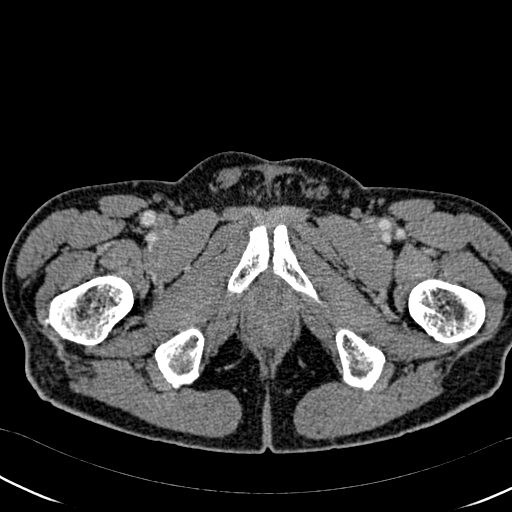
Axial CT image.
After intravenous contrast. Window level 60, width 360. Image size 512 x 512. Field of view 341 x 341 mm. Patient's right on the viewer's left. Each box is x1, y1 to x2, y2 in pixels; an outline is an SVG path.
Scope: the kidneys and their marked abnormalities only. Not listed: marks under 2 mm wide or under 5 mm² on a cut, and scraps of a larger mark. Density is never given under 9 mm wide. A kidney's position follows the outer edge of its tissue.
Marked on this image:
The slice lies below the level of the kidneys, by about 23 cm; no kidney tissue is cut.